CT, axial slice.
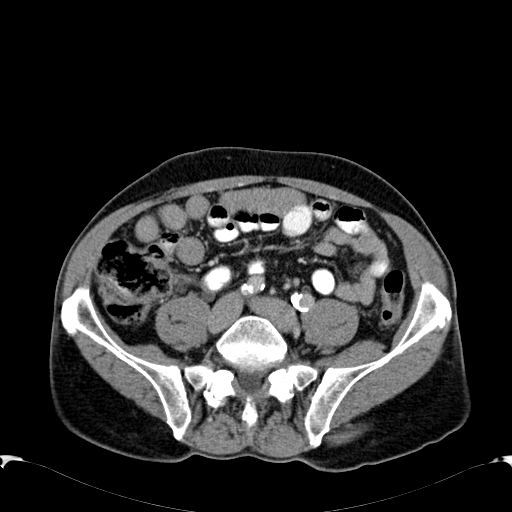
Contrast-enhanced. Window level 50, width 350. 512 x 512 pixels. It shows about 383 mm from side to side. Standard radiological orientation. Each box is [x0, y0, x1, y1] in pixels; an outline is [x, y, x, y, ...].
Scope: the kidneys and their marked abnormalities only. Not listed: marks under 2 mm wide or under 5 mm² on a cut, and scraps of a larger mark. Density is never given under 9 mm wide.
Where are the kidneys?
This slice is roughly 6 cm below the level of the kidneys and shows no kidney.
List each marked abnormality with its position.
None.